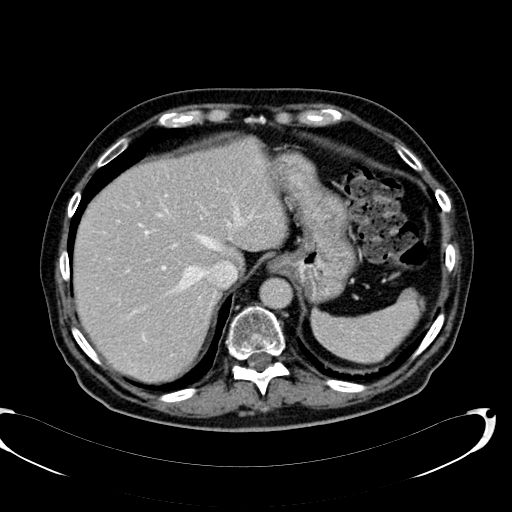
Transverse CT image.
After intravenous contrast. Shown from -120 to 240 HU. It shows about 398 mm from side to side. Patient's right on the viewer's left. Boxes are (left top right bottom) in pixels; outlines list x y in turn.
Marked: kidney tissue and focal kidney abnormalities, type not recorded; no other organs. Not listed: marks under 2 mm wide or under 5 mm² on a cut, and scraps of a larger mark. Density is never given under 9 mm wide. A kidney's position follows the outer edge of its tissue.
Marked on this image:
The slice lies above the level of the kidneys, by roughly 4 cm; no kidney tissue is cut.